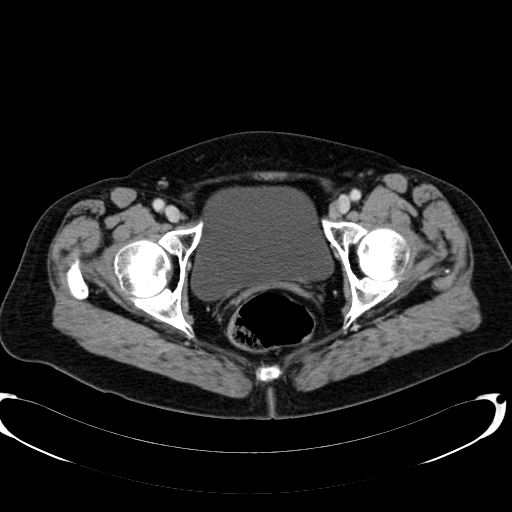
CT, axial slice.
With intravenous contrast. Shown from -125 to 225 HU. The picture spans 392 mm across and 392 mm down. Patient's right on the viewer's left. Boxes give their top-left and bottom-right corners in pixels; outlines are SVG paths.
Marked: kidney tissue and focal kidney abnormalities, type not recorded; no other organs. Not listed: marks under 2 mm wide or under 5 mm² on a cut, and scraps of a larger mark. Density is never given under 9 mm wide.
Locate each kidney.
The slice lies below the level of the kidneys, by roughly 16 cm; no kidney tissue is cut.
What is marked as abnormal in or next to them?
None.